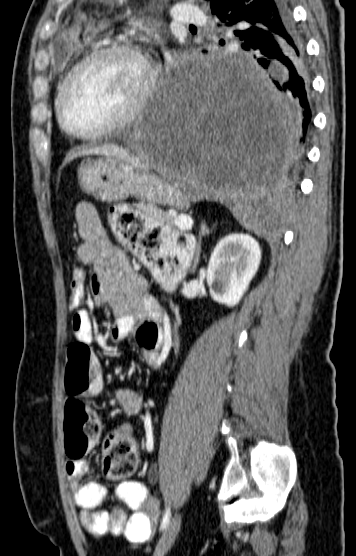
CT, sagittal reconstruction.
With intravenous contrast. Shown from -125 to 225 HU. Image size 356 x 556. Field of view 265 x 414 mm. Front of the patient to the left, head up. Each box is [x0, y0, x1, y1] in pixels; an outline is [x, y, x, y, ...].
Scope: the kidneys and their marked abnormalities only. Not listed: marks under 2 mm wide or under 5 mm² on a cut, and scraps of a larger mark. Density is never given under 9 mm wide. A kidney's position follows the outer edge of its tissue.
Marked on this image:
Left kidney tissue: outline [236, 232, 249, 234, 258, 242, 261, 248, 259, 259, 260, 265, 255, 273, 255, 276, 248, 290, 242, 295, 239, 302, 235, 302, 232, 306, 228, 306, 226, 304, 220, 304, 217, 302, 209, 292, 207, 274, 210, 258, 220, 240, 229, 234, 234, 234].
No lesion is recorded in the left kidney on this cut.